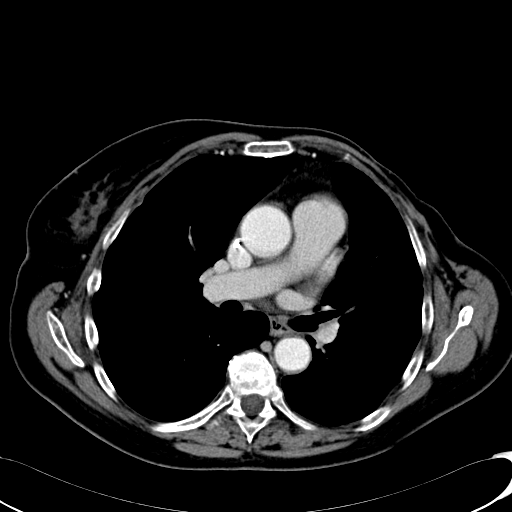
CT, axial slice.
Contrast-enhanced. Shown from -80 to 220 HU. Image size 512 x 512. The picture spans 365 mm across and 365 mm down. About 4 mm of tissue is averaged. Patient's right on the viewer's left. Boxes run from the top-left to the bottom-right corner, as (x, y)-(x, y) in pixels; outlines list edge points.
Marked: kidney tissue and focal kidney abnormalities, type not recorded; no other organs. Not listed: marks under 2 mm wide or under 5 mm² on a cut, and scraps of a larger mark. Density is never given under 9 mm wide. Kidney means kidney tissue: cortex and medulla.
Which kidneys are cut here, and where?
The slice lies above the level of the kidneys, by roughly 12 cm; no kidney tissue is cut.
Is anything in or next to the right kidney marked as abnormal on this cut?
No.
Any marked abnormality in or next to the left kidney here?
No.